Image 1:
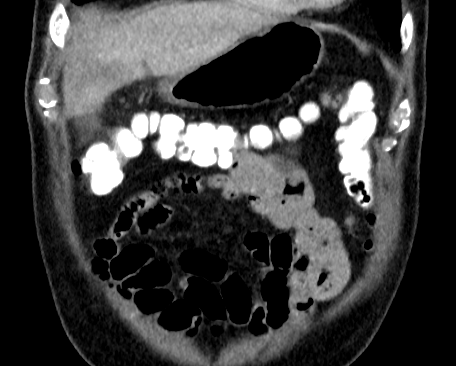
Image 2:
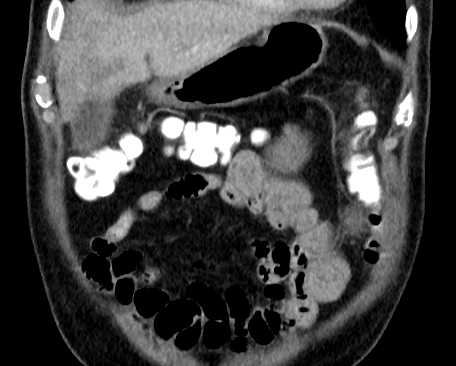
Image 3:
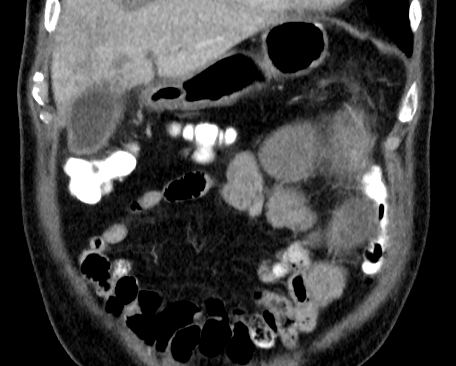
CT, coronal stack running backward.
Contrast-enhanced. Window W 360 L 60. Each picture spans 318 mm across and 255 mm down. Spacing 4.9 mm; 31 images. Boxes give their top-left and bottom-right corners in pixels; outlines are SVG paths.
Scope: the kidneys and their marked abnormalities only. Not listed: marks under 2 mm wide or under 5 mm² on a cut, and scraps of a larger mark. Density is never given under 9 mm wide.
A lesion on the left continues beyond image 3.
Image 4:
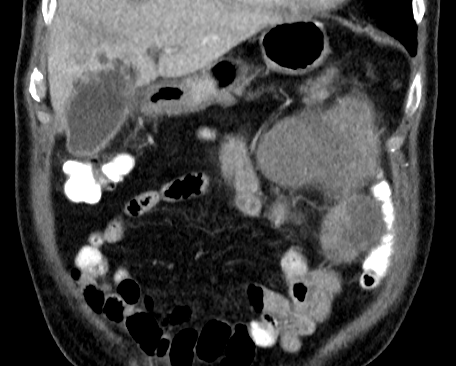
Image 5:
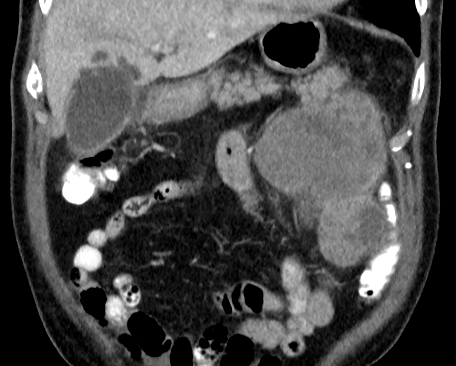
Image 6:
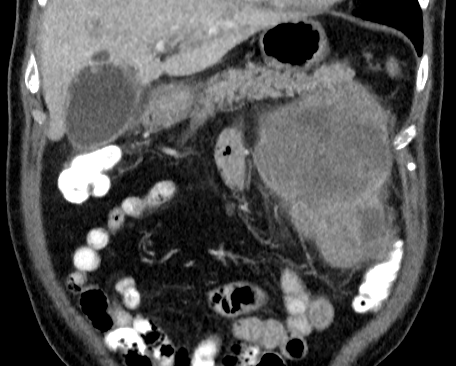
The left kidney shows a lesion that goes on past image 6.
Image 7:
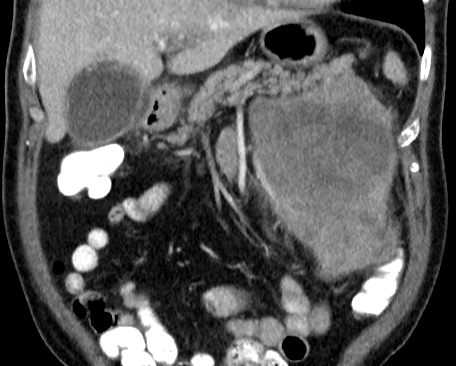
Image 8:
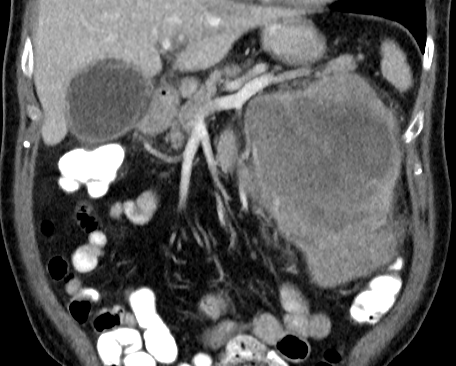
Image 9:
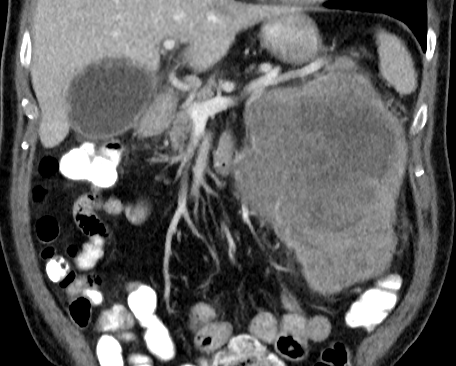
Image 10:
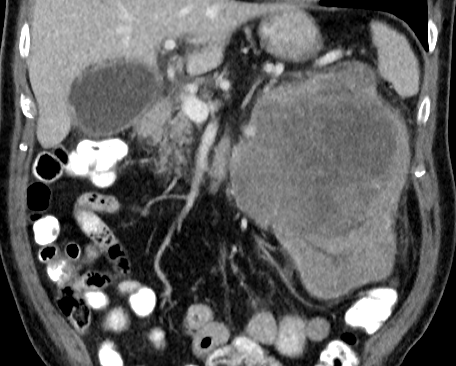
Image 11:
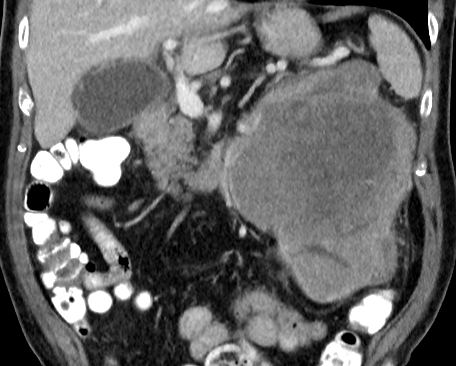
The left kidney shows a lesion that goes on past image 11.
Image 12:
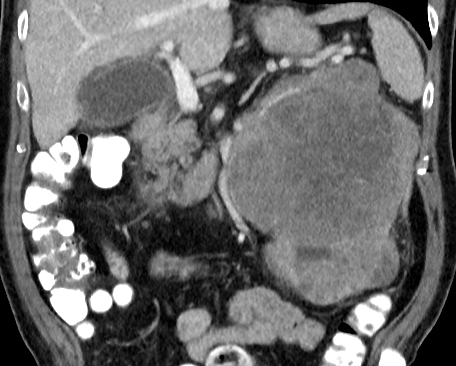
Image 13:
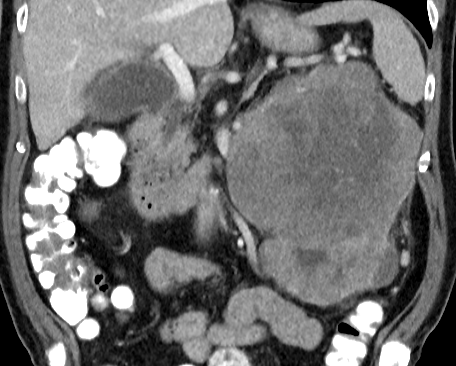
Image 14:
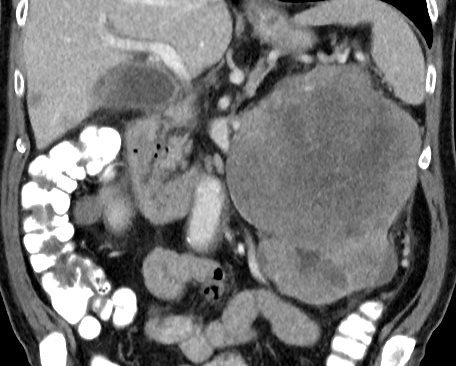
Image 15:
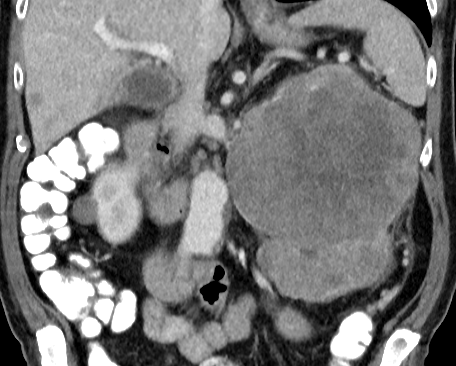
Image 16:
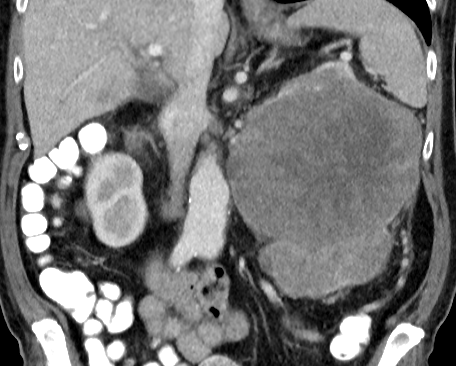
The right kidney comes into view on image 14. Left kidney: first seen on image 16. The right kidney has a lesion of 2.3 x 1.9 cm, anterolateral lower third, on images 13 to 16, widest on image 14 at x1=73 y1=195 x2=105 y2=226; mean about 45 HU, hypodense to the adjacent parenchyma (95 HU). The left kidney shows a lesion that goes on past image 16.
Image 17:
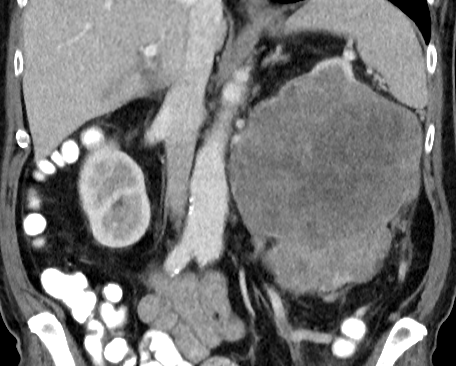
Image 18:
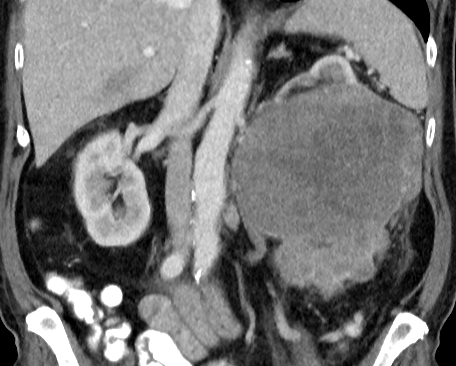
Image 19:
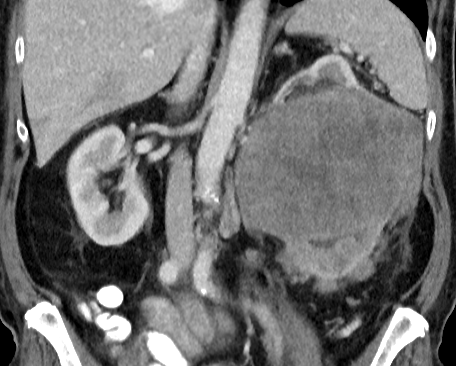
On image 17, right kidney x1=77 y1=139 x2=152 y2=252 and left kidney outline M335 57L341 58L350 64L354 70L356 77L361 82L355 83L350 81L337 80L336 77L313 76L306 78L304 80L305 82L299 87L301 93L290 95L285 98L275 97L295 76L310 71L317 63Z. The left kidney shows a lesion that goes on past image 19.
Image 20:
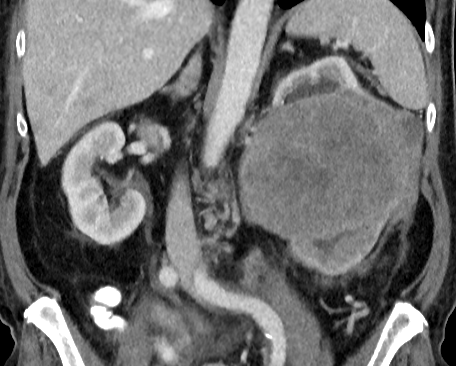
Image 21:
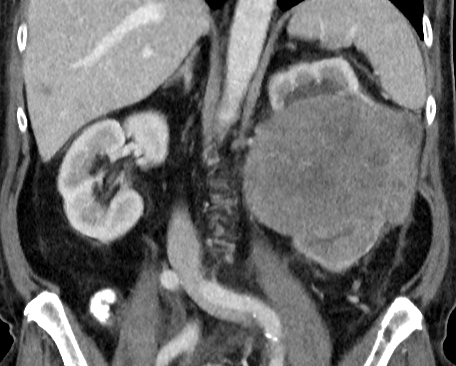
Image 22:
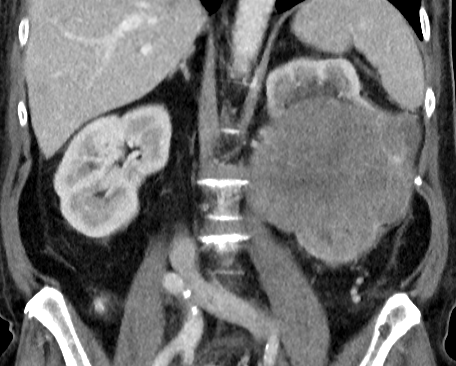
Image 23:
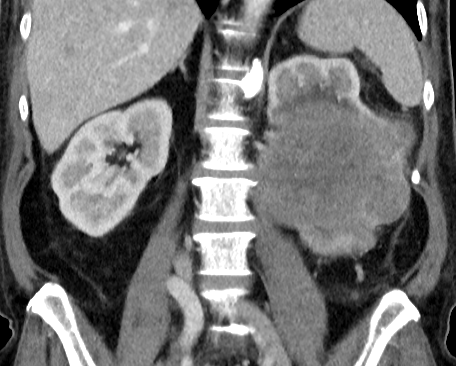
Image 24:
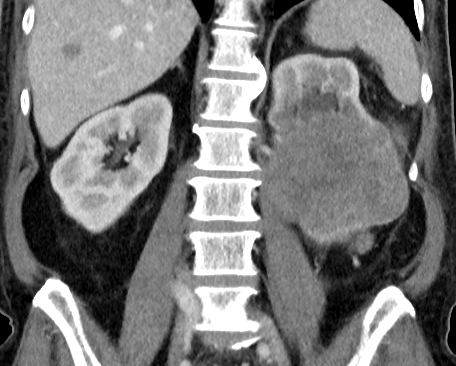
On image 21, right kidney x1=56 y1=111 x2=170 y2=246 and left kidney outline M329 58L346 60L355 71L358 77L360 87L365 94L374 102L371 103L353 100L352 98L357 95H356H342L333 97L309 98L292 103L289 106L284 107L280 110L274 111L272 109L269 86L276 74L298 63H310L317 60Z. The right kidney has a lesion of 0.5 x 0.3 cm, lateral middle third, on image 23 at x1=85 y1=163 x2=94 y2=171. The left kidney shows a lesion that goes on past image 24.
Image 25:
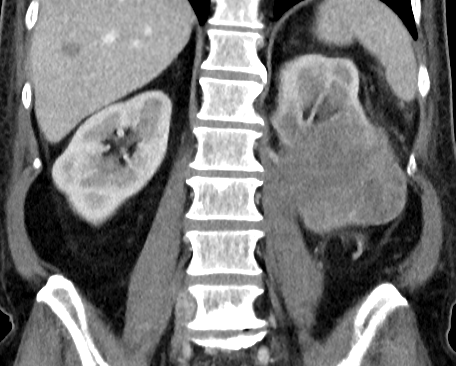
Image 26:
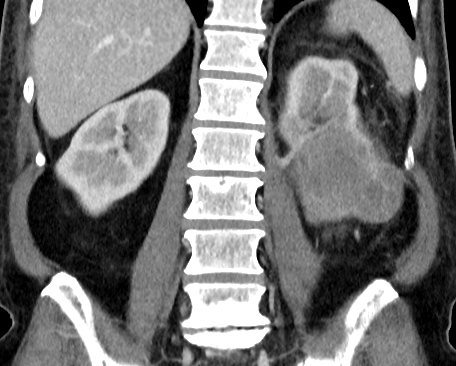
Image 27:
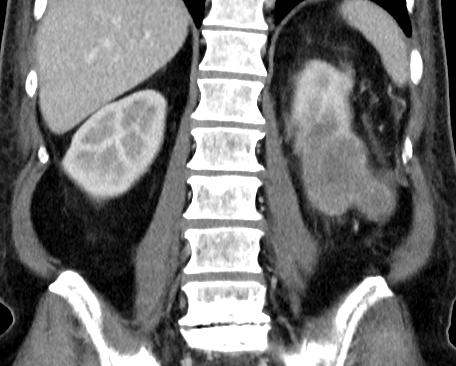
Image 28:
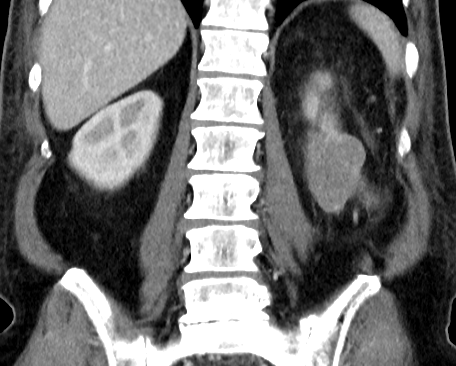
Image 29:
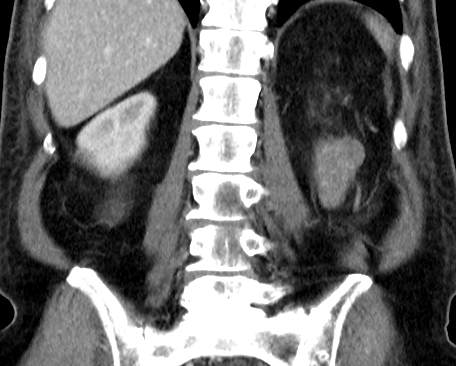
On image 26, right kidney x1=54 y1=85 x2=172 y2=216 and left kidney outline M309 56H319L328 60L346 59L350 60L355 65L358 71V90L356 104L365 126L363 130H353L344 126H320L291 130V135L281 134L278 115L286 103L289 74L299 62Z. The left kidney shows a lesion that goes on past image 29. The left kidney ends on image 28.
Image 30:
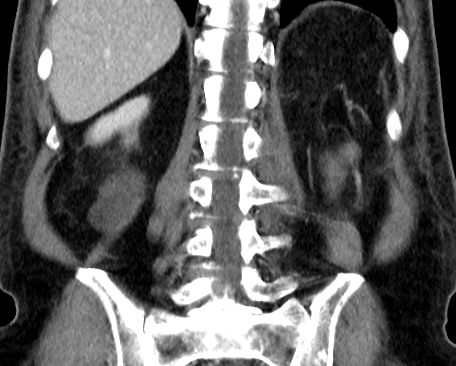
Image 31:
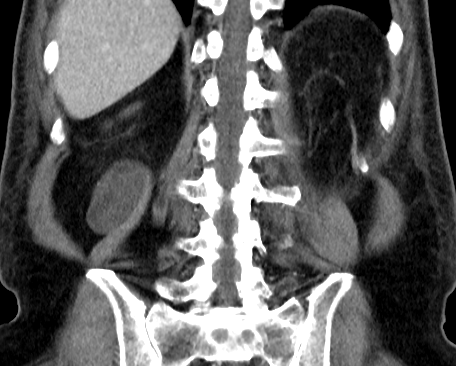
17.4 x 13.2 cm lesion of the left kidney, on images 2 to 30, widest on image 13 at outline M353 60L366 63L376 75L375 85L379 93L392 103L401 107L407 113L408 116L418 124L420 134V147L413 173V185L408 202L405 207L401 210L393 228L390 231V233L393 234L398 265V272L395 278L388 285L376 288H367L360 292L351 294L349 296H345L332 305L320 307L317 305H311L299 297L288 292L271 275L265 272V268L258 260V249L261 246L262 240L266 238L258 234L259 231L242 216L240 211L233 203L225 174V165L233 136L240 131V124L237 121L240 114L255 109L260 102L270 95L273 88L288 76L295 74H306L319 64H345Z; attenuation near 50 HU. The right kidney ends on image 30.
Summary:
The right kidney measures about 13 cm from pole to pole (tissue volume about 250 mL), with two marked lesions.
The left kidney has about 100 mL of tissue and one marked lesion.